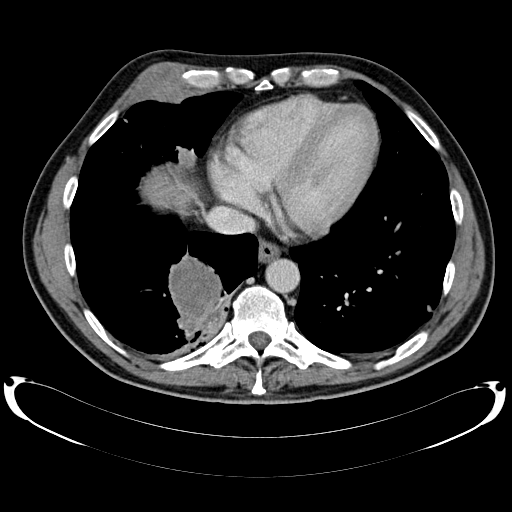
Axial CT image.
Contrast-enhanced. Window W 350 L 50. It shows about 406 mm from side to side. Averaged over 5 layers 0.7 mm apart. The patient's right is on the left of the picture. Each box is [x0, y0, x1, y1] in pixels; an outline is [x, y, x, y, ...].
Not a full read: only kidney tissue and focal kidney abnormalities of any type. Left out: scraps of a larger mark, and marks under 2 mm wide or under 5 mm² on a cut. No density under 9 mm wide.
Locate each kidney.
No kidney is on this slice, which lies roughly 7 cm above the level of the kidneys.
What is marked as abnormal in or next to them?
None.